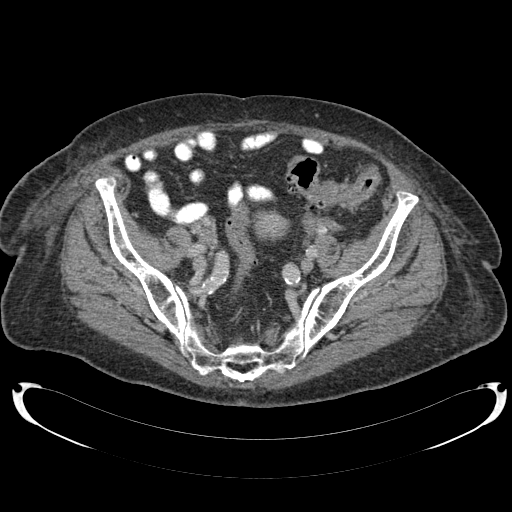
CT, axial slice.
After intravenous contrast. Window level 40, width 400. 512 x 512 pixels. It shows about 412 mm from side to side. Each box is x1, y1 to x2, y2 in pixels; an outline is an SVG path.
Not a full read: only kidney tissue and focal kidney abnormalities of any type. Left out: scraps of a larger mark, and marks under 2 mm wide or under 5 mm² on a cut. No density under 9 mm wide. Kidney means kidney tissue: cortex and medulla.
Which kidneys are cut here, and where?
No kidney is on this slice, which lies about 9 cm below the level of the kidneys.
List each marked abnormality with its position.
None.